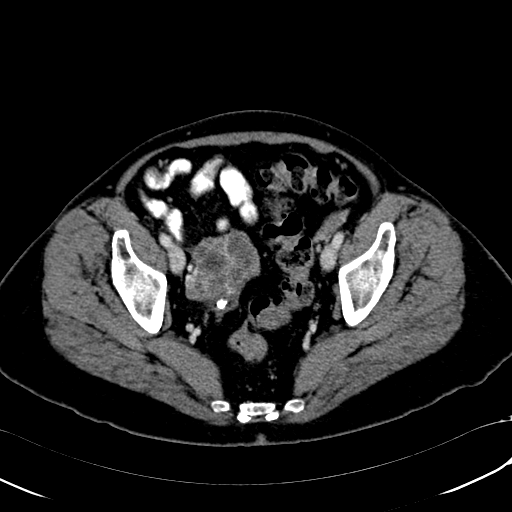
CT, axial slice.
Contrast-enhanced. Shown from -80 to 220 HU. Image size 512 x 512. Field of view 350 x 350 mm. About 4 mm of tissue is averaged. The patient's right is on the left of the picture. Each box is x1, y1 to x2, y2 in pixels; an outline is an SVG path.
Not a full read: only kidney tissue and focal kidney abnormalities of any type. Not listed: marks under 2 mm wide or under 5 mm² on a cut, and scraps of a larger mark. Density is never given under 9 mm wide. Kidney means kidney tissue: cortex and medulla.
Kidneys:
This slice is roughly 12 cm below the level of the kidneys and shows no kidney.